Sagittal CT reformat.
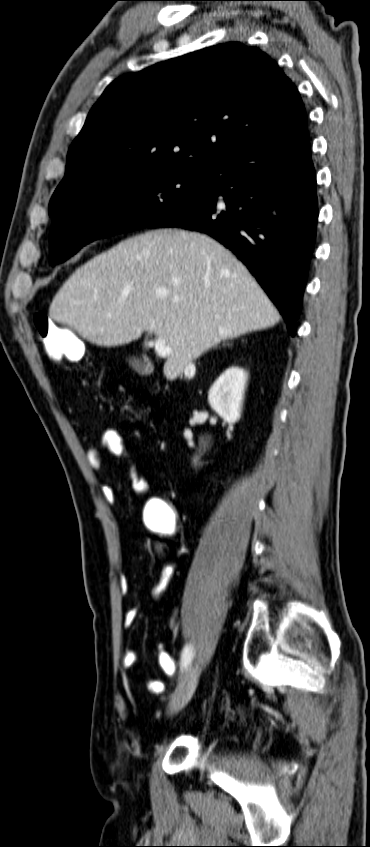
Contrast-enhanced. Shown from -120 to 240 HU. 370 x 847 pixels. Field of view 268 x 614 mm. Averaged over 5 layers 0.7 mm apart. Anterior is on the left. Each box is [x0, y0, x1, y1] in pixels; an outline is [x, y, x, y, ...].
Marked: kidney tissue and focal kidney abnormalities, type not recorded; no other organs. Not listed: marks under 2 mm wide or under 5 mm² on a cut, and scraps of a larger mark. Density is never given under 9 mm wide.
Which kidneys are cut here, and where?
Right kidney tissue: [207, 364, 249, 425].
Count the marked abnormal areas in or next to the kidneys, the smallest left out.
None.
No lesion is recorded in the right kidney on this cut.